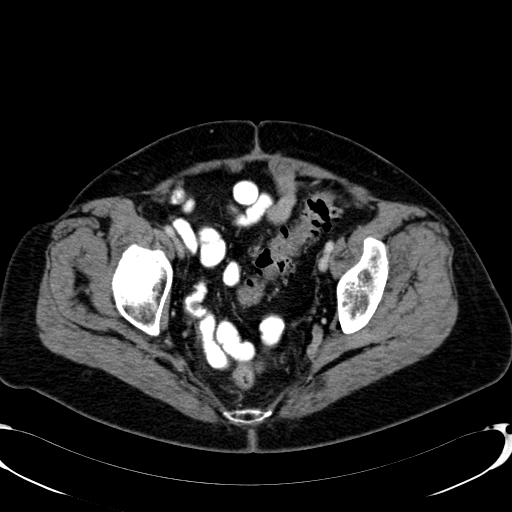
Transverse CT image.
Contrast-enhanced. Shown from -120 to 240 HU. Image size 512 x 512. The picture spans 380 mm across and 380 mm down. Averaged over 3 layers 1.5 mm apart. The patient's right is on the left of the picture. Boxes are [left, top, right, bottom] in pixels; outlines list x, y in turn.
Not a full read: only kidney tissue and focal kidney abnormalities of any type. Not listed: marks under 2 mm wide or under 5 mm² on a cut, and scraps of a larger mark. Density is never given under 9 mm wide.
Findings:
The slice lies below the level of the kidneys, by roughly 12 cm; no kidney tissue is cut.